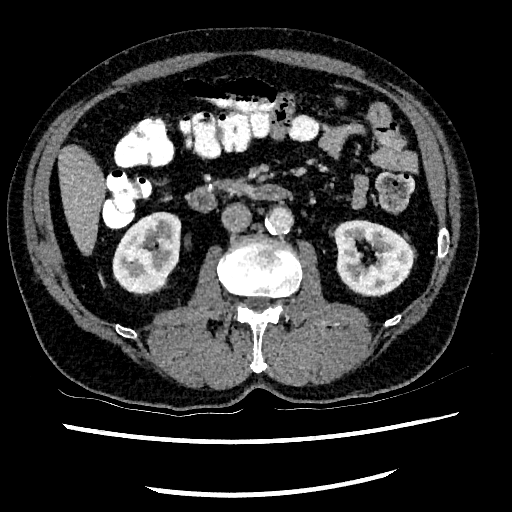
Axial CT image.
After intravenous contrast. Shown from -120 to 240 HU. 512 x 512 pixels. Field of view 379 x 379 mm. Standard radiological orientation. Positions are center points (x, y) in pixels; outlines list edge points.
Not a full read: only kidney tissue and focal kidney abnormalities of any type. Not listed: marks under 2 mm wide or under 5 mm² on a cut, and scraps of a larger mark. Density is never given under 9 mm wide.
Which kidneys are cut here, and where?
Right kidney tissue: outline (158, 212) (170, 213) (171, 215) (177, 216) (180, 219) (180, 254) (178, 255) (178, 262) (176, 266) (169, 275) (168, 284) (158, 290) (157, 292) (139, 295) (138, 293) (130, 292) (116, 280) (115, 274) (113, 273) (113, 258) (115, 257) (116, 250) (118, 249) (120, 240) (122, 239) (124, 234) (143, 217). Left kidney tissue: outline (353, 220) (365, 220) (366, 222) (380, 224) (381, 226) (389, 228) (390, 230) (396, 232) (397, 234) (403, 236) (405, 241) (408, 243) (413, 251) (413, 265) (411, 272) (396, 289) (391, 290) (386, 295) (366, 296) (354, 292) (352, 289) (350, 289) (348, 286) (344, 284) (338, 274) (338, 271) (336, 270) (336, 261) (338, 260) (338, 247) (336, 246) (335, 240) (336, 227) (339, 224) (352, 222).
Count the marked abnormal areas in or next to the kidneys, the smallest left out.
None.
No focal abnormality is recorded in either kidney on this cut.